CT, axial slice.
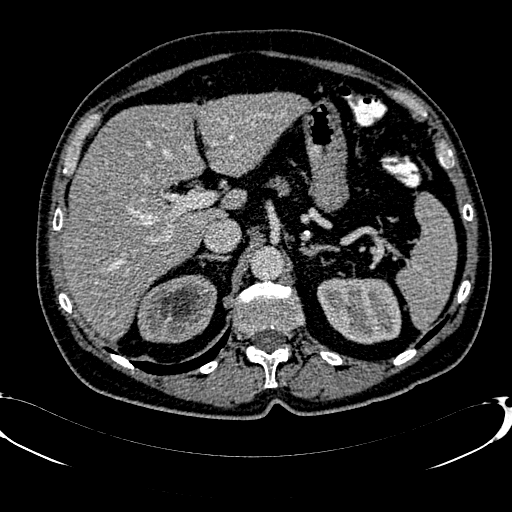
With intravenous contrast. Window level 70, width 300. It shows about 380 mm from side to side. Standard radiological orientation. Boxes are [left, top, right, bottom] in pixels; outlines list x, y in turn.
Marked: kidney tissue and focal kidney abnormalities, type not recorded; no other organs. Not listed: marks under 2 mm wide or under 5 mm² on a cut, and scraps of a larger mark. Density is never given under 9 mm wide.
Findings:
Right kidney tissue: [136, 274, 218, 345], cut through its upper pole. The left renal parenchyma is at [316, 277, 404, 346], at the level of its upper pole.
No focal abnormality is recorded in either kidney on this cut.